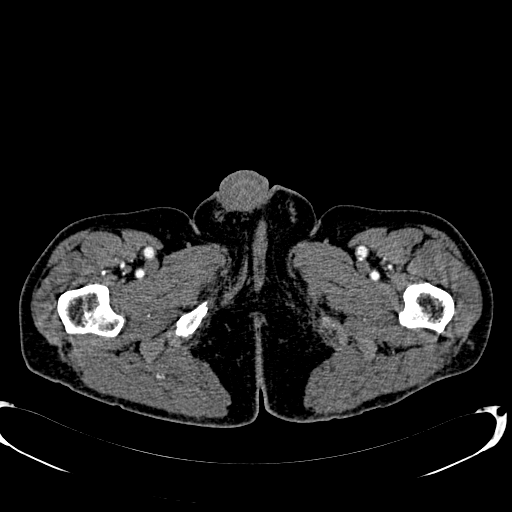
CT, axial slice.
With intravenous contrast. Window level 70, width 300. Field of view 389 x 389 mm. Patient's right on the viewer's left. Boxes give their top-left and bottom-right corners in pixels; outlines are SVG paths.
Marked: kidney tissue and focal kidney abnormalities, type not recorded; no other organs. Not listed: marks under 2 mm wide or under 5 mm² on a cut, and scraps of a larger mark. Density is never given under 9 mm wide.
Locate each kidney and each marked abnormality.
The slice lies below the level of the kidney, by roughly 24 cm; no kidney tissue is cut.